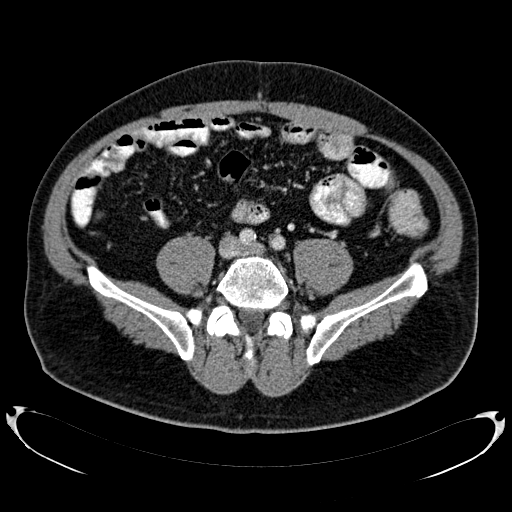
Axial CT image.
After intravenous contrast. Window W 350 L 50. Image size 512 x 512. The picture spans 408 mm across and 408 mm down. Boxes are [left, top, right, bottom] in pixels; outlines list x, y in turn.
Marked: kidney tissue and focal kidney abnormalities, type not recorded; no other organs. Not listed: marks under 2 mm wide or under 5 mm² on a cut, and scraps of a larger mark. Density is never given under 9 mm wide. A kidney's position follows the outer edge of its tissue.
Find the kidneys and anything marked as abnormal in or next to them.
The slice lies below the level of the kidneys, by less than 3 cm; no kidney tissue is cut.